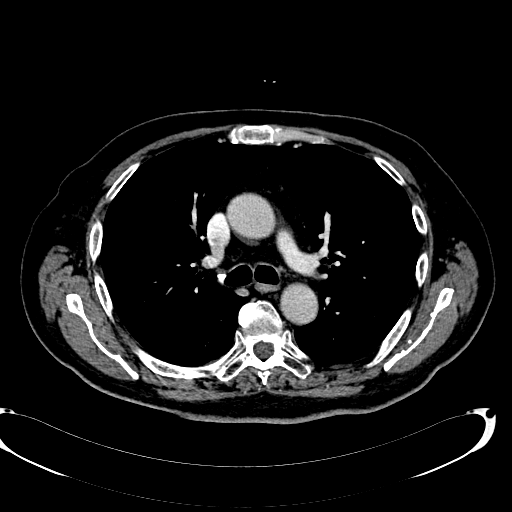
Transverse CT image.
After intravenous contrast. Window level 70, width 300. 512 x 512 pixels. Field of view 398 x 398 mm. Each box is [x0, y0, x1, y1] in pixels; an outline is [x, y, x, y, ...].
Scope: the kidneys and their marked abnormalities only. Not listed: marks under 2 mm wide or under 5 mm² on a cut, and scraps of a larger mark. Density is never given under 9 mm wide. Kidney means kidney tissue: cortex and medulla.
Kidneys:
This slice is roughly 17 cm above the level of the kidneys and shows no kidney.